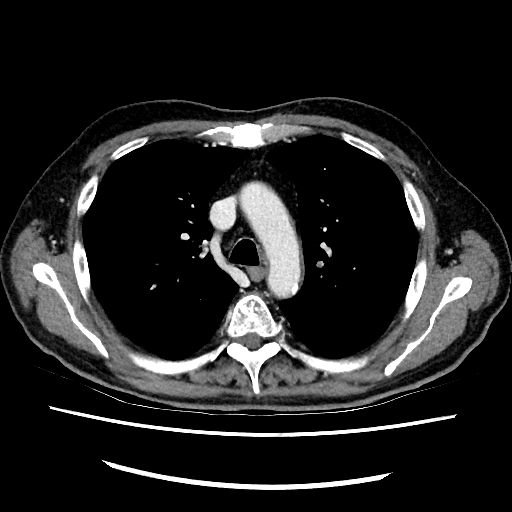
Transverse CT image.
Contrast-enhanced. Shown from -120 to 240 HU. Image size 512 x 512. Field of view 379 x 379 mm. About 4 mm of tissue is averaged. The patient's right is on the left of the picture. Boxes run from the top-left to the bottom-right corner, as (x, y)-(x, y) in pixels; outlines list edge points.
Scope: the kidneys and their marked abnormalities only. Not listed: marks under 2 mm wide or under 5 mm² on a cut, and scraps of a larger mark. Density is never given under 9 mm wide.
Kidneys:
This slice is about 20 cm above the level of the kidneys and shows no kidney.